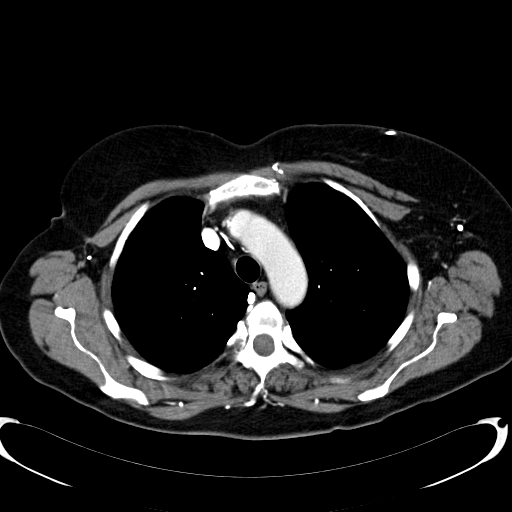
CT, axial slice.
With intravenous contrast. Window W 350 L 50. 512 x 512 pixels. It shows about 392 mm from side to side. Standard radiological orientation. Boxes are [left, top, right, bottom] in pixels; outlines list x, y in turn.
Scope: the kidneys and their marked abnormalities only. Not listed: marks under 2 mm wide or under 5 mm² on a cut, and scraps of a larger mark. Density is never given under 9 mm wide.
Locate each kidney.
The slice lies above the level of the kidneys, by about 23 cm; no kidney tissue is cut.
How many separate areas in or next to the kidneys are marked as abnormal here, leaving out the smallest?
None.